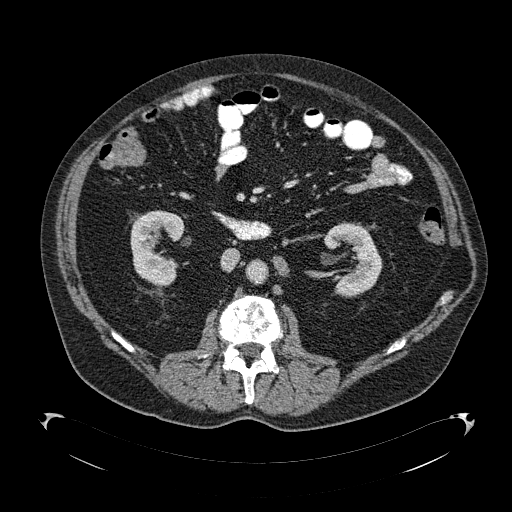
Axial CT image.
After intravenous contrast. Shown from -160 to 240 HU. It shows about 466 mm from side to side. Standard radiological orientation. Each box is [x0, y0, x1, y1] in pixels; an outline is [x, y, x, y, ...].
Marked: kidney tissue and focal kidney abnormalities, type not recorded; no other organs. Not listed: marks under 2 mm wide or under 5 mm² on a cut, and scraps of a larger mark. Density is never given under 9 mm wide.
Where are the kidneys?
Right kidney tissue: outline [152, 211, 164, 211, 173, 213, 179, 216, 184, 223, 184, 232, 177, 242, 172, 241, 169, 231, 169, 230, 168, 232, 163, 227, 161, 227, 158, 230, 158, 240, 157, 237, 155, 237, 155, 247, 153, 249, 154, 253, 171, 263, 176, 270, 176, 279, 169, 285, 155, 285, 148, 280, 144, 279, 136, 271, 133, 262, 133, 252, 131, 249, 132, 230, 139, 218]. Left kidney tissue: outline [342, 223, 353, 223, 369, 231, 382, 258, 381, 273, 376, 284, 372, 288, 350, 298, 337, 296, 335, 293, 335, 285, 343, 276, 351, 271, 354, 271, 359, 264, 359, 261, 356, 258, 356, 254, 351, 250, 353, 244, 342, 241, 340, 246, 332, 249, 328, 249, 324, 244, 325, 235, 330, 230].
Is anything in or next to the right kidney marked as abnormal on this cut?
No. The right kidney shows no marked focal abnormality here.
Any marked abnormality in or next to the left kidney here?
No. No focal abnormality is recorded in the left kidney on this cut.